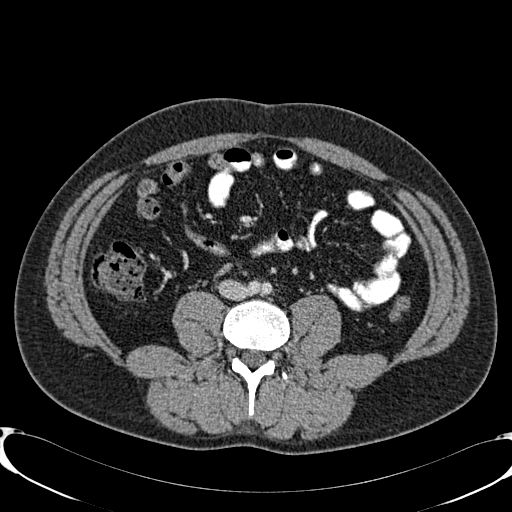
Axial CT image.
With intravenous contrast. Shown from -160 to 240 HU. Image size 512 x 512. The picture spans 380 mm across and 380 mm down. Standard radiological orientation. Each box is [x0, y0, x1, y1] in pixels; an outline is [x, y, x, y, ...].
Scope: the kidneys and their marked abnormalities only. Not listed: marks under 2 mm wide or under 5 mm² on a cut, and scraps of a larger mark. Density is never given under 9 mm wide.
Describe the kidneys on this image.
No kidney is on this slice, which lies roughly 4 cm below the level of the kidneys.